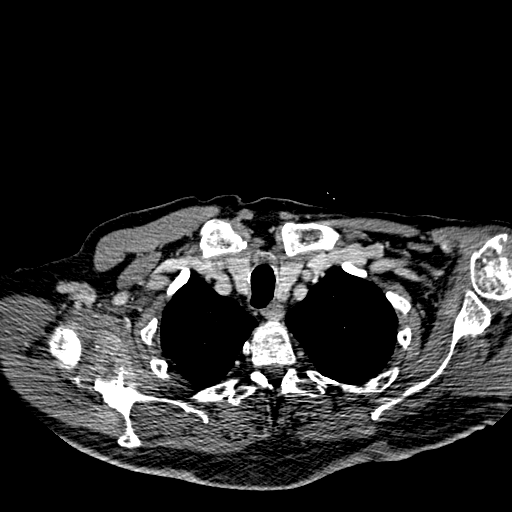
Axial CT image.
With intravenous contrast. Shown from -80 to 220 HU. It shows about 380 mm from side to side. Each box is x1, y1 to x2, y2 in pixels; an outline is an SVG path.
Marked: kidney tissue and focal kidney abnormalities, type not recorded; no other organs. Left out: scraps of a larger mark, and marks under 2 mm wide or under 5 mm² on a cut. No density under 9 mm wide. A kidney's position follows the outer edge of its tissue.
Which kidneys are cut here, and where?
The slice lies above the level of the kidney, by roughly 24 cm; no kidney tissue is cut.
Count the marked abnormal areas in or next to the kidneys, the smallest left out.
None.